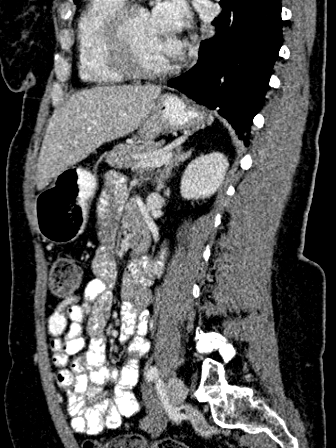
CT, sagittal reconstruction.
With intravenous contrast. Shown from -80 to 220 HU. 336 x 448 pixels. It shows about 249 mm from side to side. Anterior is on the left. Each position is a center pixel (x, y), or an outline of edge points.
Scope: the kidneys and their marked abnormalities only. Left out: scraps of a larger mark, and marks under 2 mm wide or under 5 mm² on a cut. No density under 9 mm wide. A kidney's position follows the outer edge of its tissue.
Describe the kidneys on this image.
Left kidney tissue: outline (208, 153) (221, 153) (227, 157) (228, 168) (225, 174) (225, 182) (216, 193) (212, 194) (205, 199) (196, 201) (187, 200) (182, 196) (181, 193) (181, 182) (183, 173) (186, 170) (187, 166) (193, 160).
No focal lesion is recorded in the left kidney on this cut.